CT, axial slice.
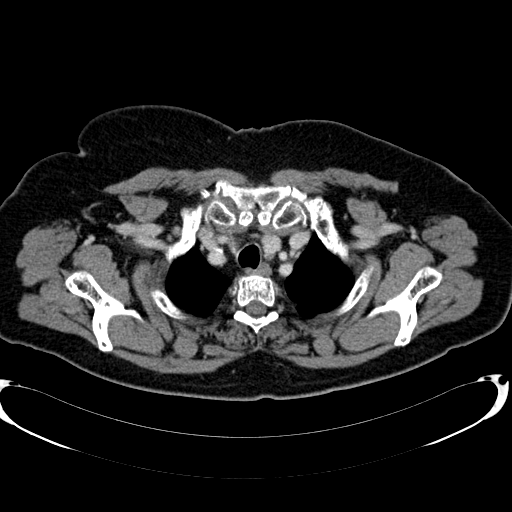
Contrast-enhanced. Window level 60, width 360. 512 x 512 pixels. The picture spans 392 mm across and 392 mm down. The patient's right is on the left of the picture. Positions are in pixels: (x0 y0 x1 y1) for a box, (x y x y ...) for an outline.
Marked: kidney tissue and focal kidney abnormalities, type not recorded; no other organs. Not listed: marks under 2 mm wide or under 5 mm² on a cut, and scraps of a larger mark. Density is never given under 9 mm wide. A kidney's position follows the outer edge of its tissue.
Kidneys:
This slice is about 21 cm above the level of the kidneys and shows no kidney.